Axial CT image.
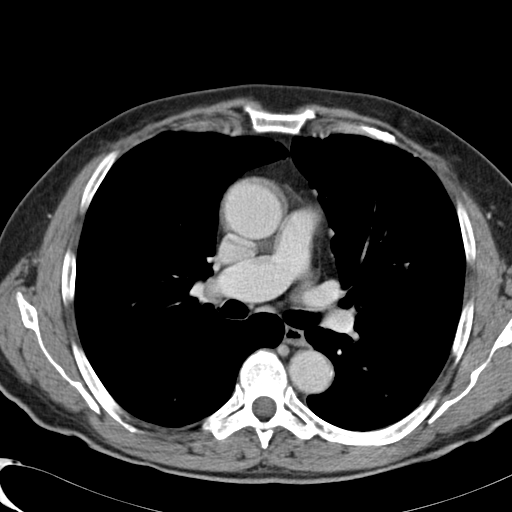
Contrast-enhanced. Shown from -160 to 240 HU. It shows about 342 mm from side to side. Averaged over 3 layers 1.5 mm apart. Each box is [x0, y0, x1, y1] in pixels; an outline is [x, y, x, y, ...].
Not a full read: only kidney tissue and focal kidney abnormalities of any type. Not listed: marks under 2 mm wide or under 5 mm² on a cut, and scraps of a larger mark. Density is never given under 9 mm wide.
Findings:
The slice lies above the level of the kidneys, by about 15 cm; no kidney tissue is cut.